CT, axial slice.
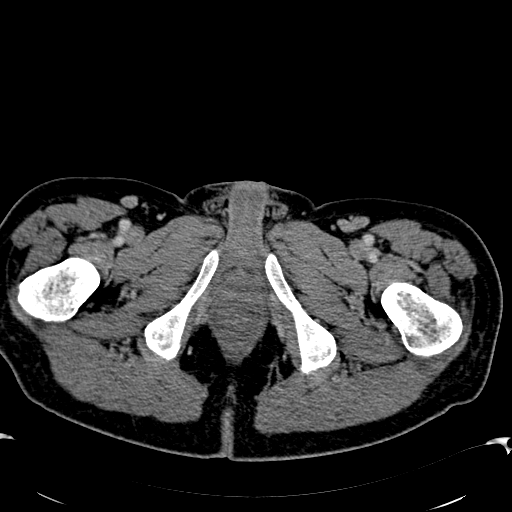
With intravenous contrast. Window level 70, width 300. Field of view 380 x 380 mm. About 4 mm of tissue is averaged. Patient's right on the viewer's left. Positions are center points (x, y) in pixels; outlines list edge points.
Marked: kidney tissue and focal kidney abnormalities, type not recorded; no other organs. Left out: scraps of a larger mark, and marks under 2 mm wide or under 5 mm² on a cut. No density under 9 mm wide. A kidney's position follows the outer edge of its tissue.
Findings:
The slice lies below the level of the kidneys, by roughly 15 cm; no kidney tissue is cut.